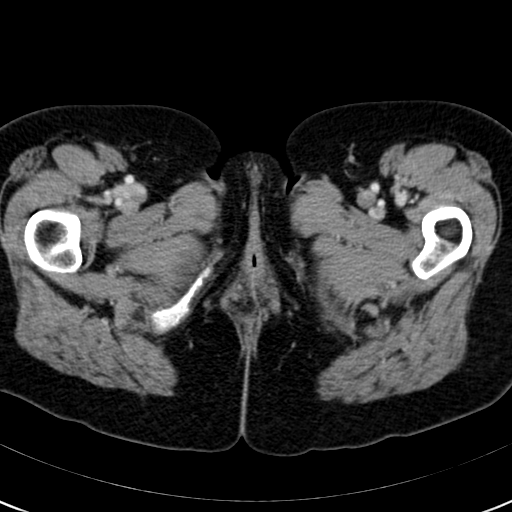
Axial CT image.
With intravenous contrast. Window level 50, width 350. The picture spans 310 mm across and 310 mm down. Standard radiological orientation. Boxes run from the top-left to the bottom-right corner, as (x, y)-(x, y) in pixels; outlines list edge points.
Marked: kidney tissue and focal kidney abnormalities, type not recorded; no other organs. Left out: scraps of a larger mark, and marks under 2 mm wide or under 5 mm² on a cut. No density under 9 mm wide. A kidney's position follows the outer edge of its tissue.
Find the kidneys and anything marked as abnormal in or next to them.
This slice is about 26 cm below the level of the kidneys and shows no kidney.